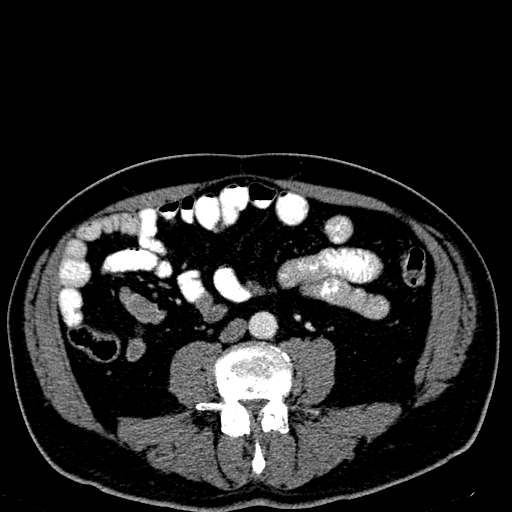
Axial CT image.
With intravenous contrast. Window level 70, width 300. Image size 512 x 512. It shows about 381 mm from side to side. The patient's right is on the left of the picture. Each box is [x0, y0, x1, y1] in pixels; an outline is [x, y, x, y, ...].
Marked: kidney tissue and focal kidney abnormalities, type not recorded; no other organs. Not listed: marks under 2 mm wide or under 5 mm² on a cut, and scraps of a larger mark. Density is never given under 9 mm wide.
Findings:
This slice is roughly 3 cm below the level of the kidneys and shows no kidney.